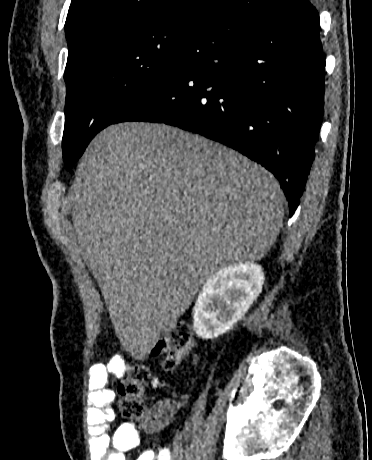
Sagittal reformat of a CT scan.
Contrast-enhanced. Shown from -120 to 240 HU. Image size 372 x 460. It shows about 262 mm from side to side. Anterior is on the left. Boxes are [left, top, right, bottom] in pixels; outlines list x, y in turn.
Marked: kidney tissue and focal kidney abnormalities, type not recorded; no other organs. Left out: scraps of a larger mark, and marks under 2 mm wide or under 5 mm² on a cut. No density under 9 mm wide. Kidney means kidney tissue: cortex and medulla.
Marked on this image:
Right kidney [192, 262, 266, 340].
The right kidney shows no marked lesion here.